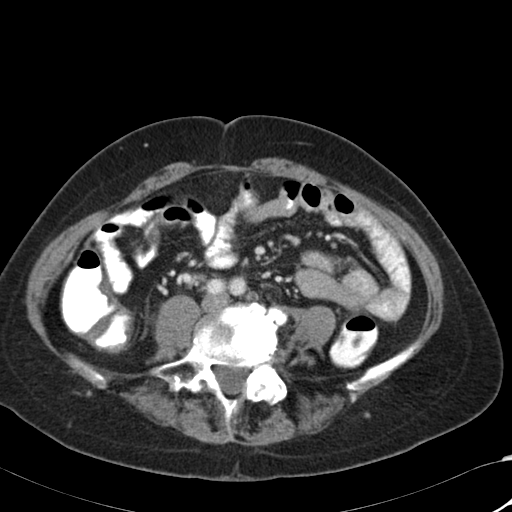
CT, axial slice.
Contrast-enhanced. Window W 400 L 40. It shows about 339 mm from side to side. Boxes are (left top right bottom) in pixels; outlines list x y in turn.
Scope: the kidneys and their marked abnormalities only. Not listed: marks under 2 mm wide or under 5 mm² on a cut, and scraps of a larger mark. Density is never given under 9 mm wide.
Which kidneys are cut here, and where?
This slice is roughly 3 cm below the level of the kidney and shows no kidney.
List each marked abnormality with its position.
None.